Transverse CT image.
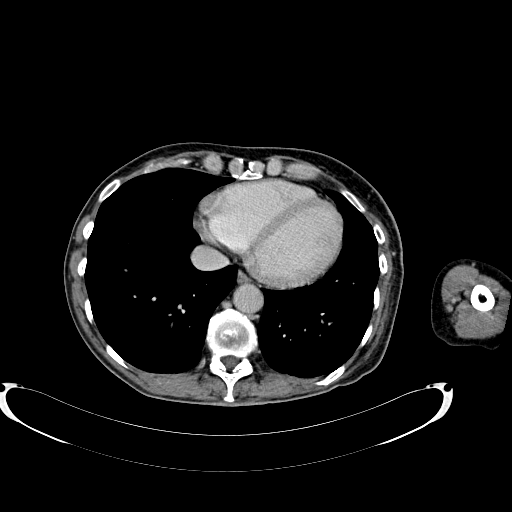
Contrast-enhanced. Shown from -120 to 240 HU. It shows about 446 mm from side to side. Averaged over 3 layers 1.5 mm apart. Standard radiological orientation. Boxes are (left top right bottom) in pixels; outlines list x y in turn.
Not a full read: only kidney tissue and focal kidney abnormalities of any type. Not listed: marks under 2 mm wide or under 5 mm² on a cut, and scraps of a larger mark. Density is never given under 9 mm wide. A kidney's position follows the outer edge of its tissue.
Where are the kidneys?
No kidney is on this slice, which lies about 7 cm above the level of the kidneys.
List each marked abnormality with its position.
None.